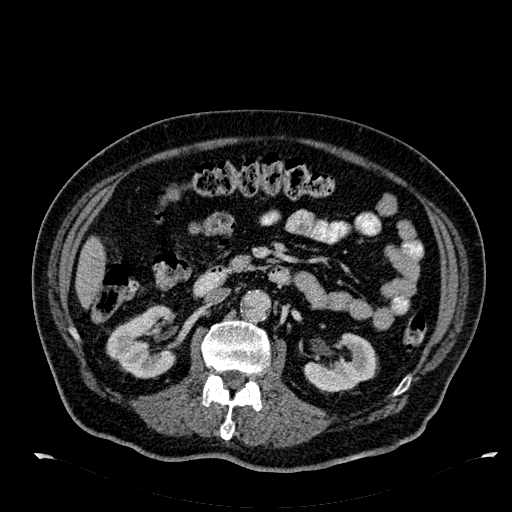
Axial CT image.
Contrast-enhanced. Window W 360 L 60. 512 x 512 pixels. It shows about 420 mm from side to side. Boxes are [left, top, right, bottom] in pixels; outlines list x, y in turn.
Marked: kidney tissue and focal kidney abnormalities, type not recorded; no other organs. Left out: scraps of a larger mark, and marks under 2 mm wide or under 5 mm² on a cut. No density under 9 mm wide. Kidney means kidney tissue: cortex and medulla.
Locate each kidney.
Right kidney [105, 304, 178, 380]; the slice crosses its mid portion. The left renal parenchyma is at [302, 331, 377, 395], at the level of its mid portion.
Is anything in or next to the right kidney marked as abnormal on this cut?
No. No focal abnormality is marked in the right kidney on this image.
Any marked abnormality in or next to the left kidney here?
No. No focal abnormality is marked in the left kidney on this image.